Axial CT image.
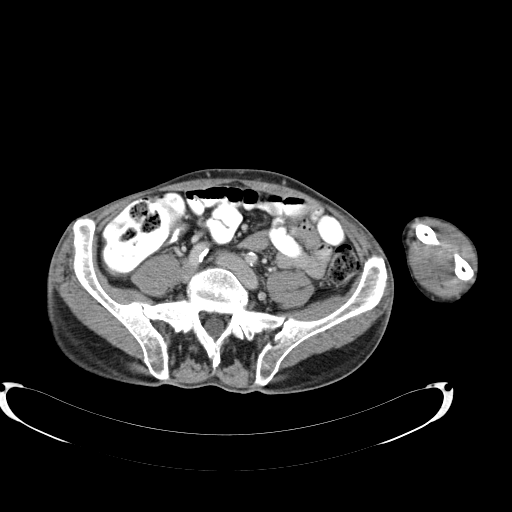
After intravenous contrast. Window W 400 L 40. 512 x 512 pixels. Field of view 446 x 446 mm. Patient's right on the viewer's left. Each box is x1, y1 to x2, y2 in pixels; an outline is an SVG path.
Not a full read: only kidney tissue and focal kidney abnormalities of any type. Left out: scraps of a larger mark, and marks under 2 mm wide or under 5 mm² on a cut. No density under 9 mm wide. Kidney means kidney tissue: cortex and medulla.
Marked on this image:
This slice is roughly 5 cm below the level of the kidneys and shows no kidney.